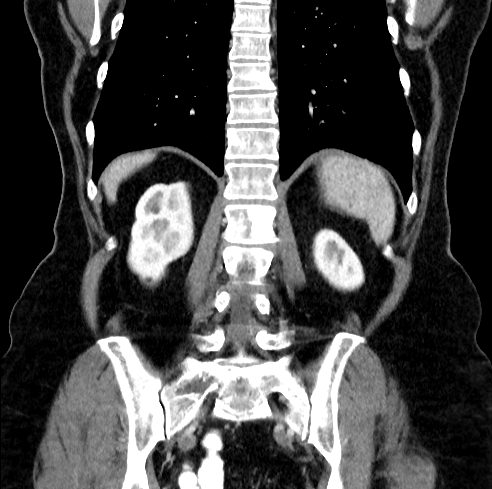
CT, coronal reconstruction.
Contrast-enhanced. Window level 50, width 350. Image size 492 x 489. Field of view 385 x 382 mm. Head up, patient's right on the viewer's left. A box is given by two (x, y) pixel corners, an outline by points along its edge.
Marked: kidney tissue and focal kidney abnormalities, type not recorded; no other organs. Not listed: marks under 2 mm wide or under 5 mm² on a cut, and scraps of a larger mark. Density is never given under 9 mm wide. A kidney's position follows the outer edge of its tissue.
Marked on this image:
The right renal parenchyma is at (126, 181)-(196, 283). The left renal parenchyma is at (312, 227)-(366, 290).
7 mm focal lesion of the right kidney, at (150, 205)-(161, 215).
No focal lesion is recorded in the left kidney on this cut.